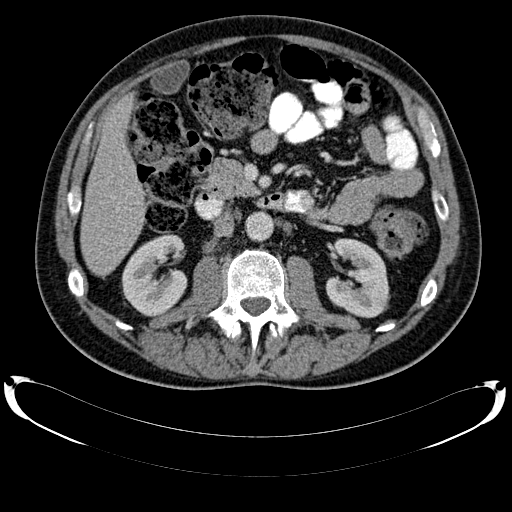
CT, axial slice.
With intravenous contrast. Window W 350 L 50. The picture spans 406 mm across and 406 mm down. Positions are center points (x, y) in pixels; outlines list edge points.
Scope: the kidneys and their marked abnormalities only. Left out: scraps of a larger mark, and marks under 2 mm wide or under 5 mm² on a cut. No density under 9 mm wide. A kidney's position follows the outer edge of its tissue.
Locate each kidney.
Right kidney tissue: outline (169, 234) (179, 237) (184, 243) (184, 249) (178, 252) (170, 252) (165, 257) (160, 259) (154, 270) (154, 272) (156, 273) (154, 277) (158, 282) (164, 281) (168, 278) (169, 272) (177, 270) (184, 275) (186, 279) (186, 289) (179, 301) (170, 310) (159, 316) (148, 317) (139, 313) (126, 300) (122, 290) (123, 272) (126, 263) (130, 260) (132, 254) (137, 249) (152, 240); the slice crosses its mid portion. Left kidney tissue: outline (339, 239) (360, 241) (373, 248) (381, 256) (386, 266) (386, 276) (389, 285) (389, 301) (387, 303) (387, 307) (380, 315) (372, 318) (361, 318) (335, 304) (326, 293) (326, 283) (328, 282) (328, 279) (331, 277) (338, 277) (343, 280) (348, 288) (357, 288) (361, 285) (361, 283) (355, 277) (356, 270) (351, 261) (348, 258) (339, 256) (333, 248) (334, 243); the slice crosses its mid portion.
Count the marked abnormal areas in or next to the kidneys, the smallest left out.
None.
No focal abnormality is recorded in either kidney on this cut.